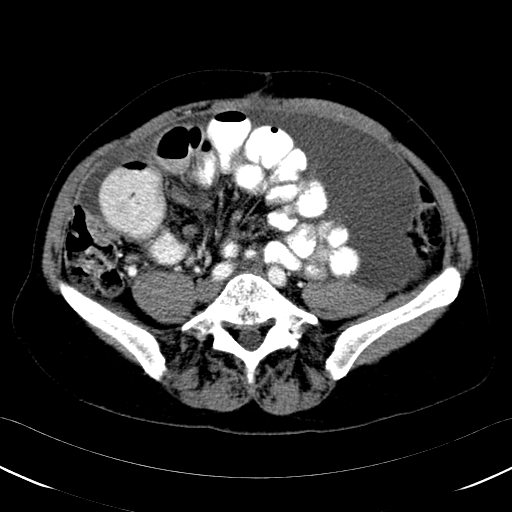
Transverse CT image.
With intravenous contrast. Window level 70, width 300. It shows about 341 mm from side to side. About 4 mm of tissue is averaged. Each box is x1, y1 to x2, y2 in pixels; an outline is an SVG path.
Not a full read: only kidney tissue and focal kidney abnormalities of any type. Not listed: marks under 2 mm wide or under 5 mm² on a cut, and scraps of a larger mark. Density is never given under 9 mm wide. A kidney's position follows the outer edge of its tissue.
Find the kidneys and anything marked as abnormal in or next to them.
This slice is roughly 6 cm below the level of the kidneys and shows no kidney.